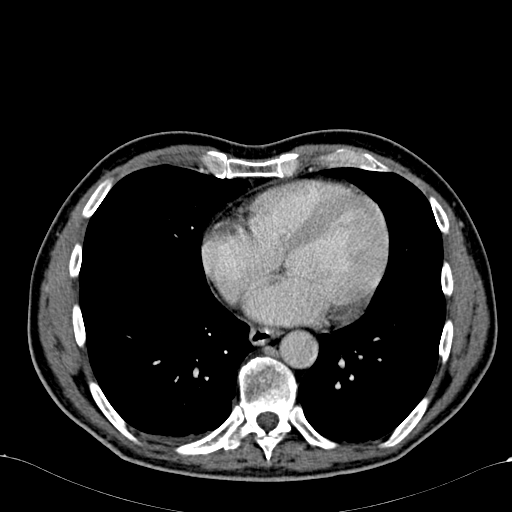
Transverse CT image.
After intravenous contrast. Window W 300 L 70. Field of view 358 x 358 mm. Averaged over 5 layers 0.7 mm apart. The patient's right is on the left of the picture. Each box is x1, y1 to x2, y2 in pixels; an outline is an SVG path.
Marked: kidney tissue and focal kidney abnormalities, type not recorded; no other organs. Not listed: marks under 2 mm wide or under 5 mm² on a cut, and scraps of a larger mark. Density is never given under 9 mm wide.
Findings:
No kidney is on this slice, which lies about 9 cm above the level of the kidney.